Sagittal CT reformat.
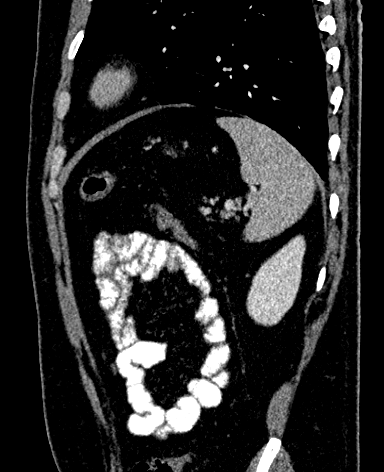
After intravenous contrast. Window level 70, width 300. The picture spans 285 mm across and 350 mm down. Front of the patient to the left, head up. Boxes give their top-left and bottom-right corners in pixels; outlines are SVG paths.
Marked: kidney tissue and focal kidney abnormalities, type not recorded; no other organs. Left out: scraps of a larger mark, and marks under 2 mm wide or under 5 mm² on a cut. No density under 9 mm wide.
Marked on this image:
Left kidney tissue: outline M295 238H300L304 241L305 254L302 262L301 282L295 300L291 307L278 322L270 326H265L255 321L248 312V293L252 286V281L257 272L264 264Z.
The left kidney shows no marked focal lesion here.